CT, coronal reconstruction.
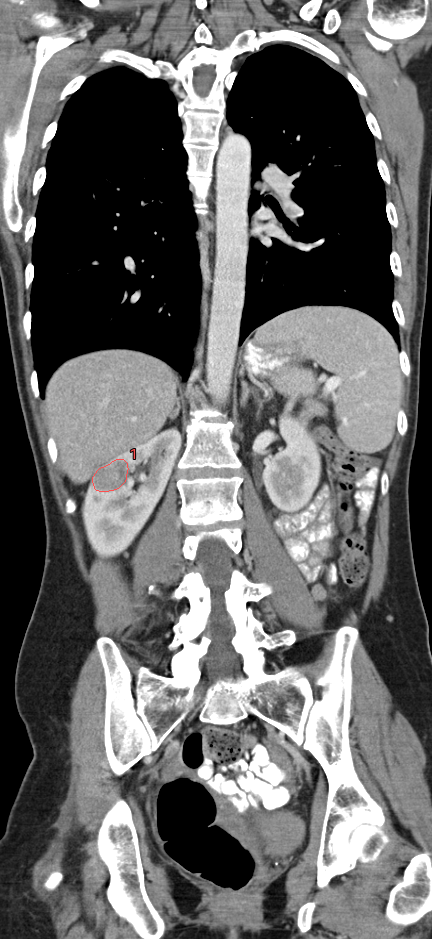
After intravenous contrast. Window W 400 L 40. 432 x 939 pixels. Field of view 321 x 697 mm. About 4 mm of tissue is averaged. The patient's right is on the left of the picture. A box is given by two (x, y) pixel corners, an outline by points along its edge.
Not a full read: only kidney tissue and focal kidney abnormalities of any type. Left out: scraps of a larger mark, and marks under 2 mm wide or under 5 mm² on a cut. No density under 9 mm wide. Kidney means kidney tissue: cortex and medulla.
Right kidney tissue: outline (169, 429) (174, 429) (179, 433) (181, 438) (181, 445) (175, 459) (175, 464) (172, 468) (170, 477) (163, 493) (143, 528) (131, 544) (124, 551) (117, 555) (101, 555) (92, 547) (90, 543) (84, 518) (85, 497) (91, 482) (94, 481) (97, 489) (102, 490) (113, 489) (118, 487) (125, 479) (125, 473) (127, 469) (125, 463) (123, 461) (117, 461) (107, 468) (101, 468) (115, 456). Left kidney tissue: outline (283, 416) (294, 417) (299, 419) (304, 424) (314, 438) (319, 448) (321, 462) (321, 473) (319, 482) (310, 500) (303, 508) (294, 512) (281, 511) (272, 502) (267, 492) (267, 488) (263, 482) (264, 468) (267, 465) (267, 462) (287, 445) (280, 433) (280, 418).
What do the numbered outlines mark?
1. Focal abnormality of the right kidney, lateral middle third, 29 by 19 mm, average density 80 HU, darker than the nearby kidney tissue (about 135 HU).